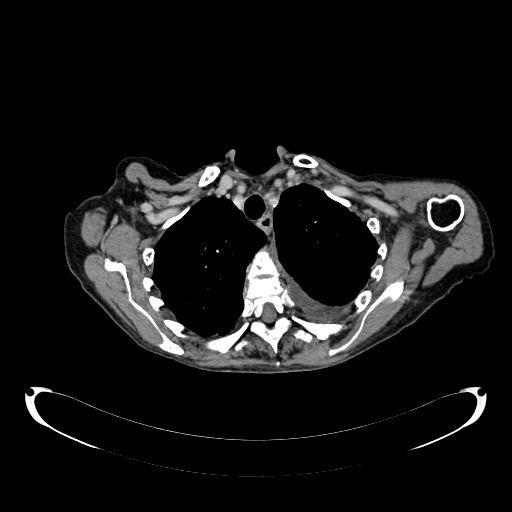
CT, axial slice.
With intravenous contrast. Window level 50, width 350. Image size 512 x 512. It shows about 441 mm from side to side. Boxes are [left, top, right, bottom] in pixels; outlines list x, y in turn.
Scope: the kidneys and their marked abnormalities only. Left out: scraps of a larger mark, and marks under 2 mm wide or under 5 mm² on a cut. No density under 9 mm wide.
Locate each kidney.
This slice is roughly 18 cm above the level of the kidneys and shows no kidney.
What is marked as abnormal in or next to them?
None.